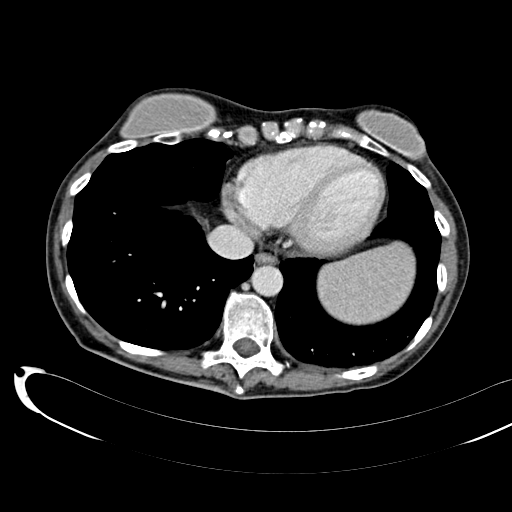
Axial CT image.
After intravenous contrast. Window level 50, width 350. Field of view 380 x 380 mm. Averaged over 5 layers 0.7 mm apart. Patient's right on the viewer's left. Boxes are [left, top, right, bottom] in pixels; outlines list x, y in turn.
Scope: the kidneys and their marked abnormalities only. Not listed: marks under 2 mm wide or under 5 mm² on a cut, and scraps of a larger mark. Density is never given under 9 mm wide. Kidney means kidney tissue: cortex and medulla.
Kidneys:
This slice is about 3 cm above the level of the kidneys and shows no kidney.